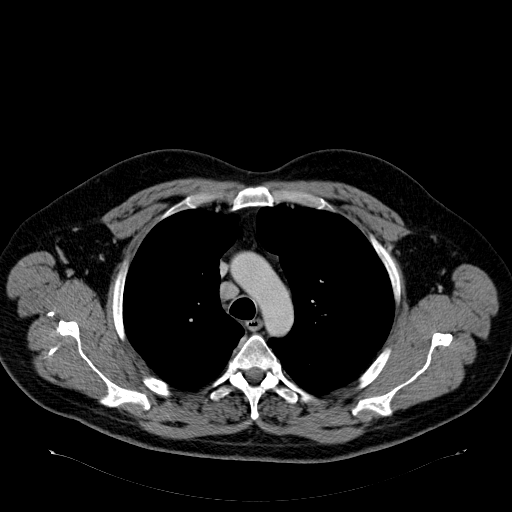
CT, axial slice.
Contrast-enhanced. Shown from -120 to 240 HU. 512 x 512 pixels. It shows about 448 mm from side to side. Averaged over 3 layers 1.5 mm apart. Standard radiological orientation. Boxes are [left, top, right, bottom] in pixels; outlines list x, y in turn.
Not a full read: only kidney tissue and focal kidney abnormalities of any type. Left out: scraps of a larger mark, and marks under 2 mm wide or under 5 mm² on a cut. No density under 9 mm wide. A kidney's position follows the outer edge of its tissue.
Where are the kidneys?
No kidney is on this slice, which lies roughly 21 cm above the level of the kidneys.
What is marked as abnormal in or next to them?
None.